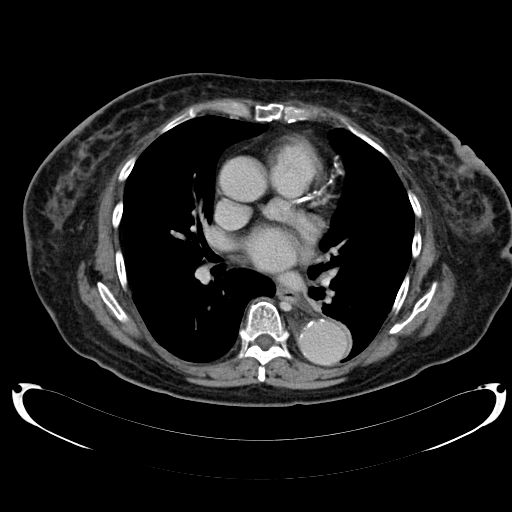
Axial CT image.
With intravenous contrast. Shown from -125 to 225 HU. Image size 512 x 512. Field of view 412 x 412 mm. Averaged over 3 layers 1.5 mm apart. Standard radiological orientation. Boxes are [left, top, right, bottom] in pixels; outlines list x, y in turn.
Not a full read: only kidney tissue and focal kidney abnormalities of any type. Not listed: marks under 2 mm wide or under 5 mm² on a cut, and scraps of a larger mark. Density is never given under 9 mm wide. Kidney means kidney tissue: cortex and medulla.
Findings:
The slice lies above the level of the kidneys, by roughly 13 cm; no kidney tissue is cut.